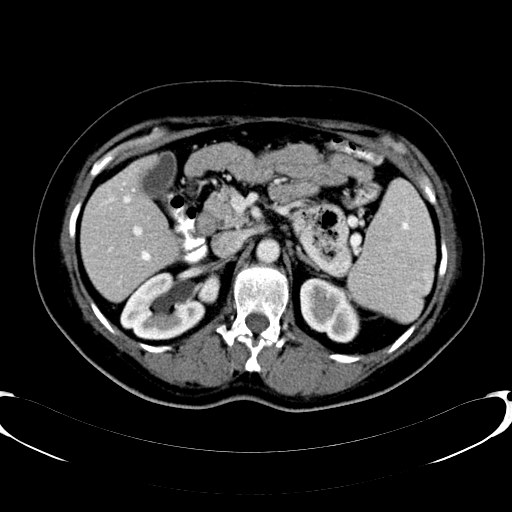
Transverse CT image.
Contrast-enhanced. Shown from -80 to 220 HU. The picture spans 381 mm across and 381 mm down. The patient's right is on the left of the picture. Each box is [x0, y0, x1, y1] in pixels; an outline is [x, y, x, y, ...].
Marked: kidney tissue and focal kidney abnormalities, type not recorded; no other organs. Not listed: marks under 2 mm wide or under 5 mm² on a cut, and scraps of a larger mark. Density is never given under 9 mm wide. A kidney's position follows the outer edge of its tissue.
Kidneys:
Right kidney tissue: outline [162, 273, 171, 274, 173, 276, 173, 284, 169, 291, 163, 294, 163, 293, 160, 297, 152, 301, 148, 306, 148, 309, 155, 314, 162, 313, 168, 315, 174, 311, 175, 306, 178, 303, 185, 303, 188, 300, 199, 300, 200, 289, 212, 277, 216, 277, 218, 279, 220, 288, 214, 301, 203, 302, 205, 313, 203, 317, 189, 330, 168, 339, 142, 339, 138, 337, 133, 331, 124, 329, 120, 323, 121, 312, 127, 305, 133, 294, 138, 289, 150, 279], at the level of its middle third. Left kidney tissue: outline [311, 279, 322, 279, 340, 288, 345, 294, 347, 300, 353, 306, 358, 318, 358, 331, 354, 338, 349, 342, 336, 342, 332, 340, 324, 332, 318, 331, 310, 327, 303, 317, 300, 304, 300, 289, 308, 280], cut through its upper third.
No focal abnormality is marked in either kidney on this image.